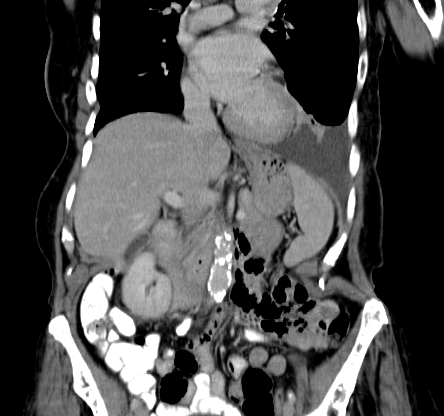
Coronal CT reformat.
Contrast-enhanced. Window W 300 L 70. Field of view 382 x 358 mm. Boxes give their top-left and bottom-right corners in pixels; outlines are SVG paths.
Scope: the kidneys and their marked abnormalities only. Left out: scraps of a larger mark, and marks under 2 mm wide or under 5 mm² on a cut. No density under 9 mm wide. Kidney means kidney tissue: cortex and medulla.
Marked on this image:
Right kidney x1=120 y1=250 x2=174 y2=321. No left kidney on this image.
No lesion is recorded in the right kidney on this cut.